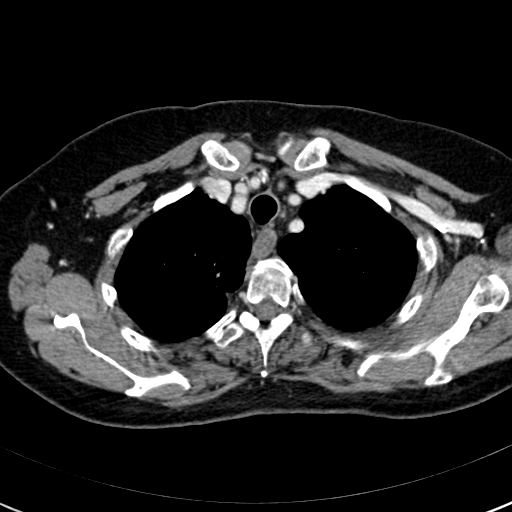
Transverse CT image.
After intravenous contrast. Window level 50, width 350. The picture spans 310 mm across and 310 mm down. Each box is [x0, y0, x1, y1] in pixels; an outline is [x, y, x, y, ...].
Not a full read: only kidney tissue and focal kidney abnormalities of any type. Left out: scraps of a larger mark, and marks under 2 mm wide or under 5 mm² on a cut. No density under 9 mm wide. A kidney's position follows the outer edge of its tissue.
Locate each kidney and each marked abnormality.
This slice is roughly 21 cm above the level of the kidneys and shows no kidney.